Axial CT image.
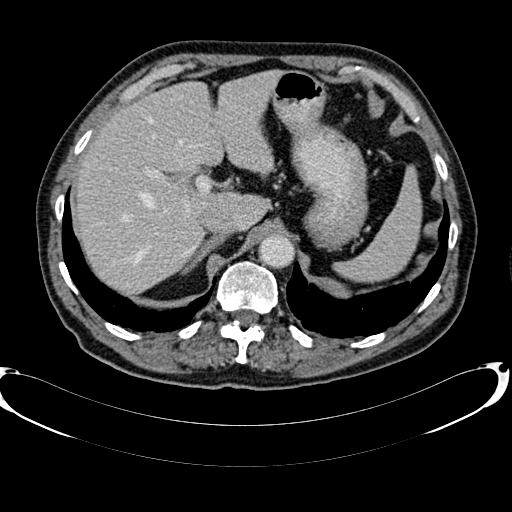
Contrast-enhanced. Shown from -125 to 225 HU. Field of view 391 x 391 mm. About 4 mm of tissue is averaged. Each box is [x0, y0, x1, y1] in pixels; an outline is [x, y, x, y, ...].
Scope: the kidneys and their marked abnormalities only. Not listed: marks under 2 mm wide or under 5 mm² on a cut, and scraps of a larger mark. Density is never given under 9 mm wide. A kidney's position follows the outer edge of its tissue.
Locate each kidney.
No kidney is on this slice, which lies less than 3 cm above the level of the kidneys.
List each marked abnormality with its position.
None.